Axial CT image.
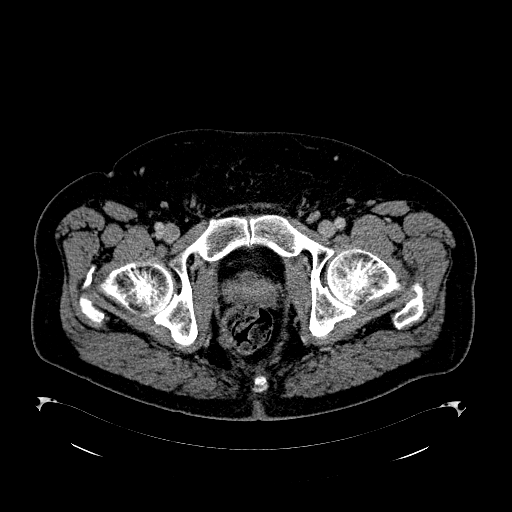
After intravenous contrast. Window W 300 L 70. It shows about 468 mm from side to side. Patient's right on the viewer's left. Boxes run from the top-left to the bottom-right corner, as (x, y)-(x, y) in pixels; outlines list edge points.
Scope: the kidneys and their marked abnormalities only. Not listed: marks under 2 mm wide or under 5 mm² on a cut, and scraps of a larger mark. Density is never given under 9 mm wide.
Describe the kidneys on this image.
The slice lies below the level of the kidneys, by about 23 cm; no kidney tissue is cut.